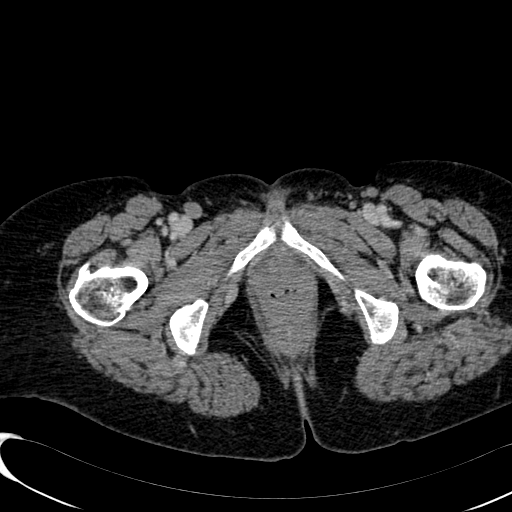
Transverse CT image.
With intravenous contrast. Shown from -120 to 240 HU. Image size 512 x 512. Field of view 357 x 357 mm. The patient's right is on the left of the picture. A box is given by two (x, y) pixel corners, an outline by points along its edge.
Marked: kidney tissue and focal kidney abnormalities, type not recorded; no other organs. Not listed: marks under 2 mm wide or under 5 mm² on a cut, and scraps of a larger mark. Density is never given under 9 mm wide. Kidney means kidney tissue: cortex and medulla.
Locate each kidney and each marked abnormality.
The slice lies below the level of the kidneys, by about 20 cm; no kidney tissue is cut.